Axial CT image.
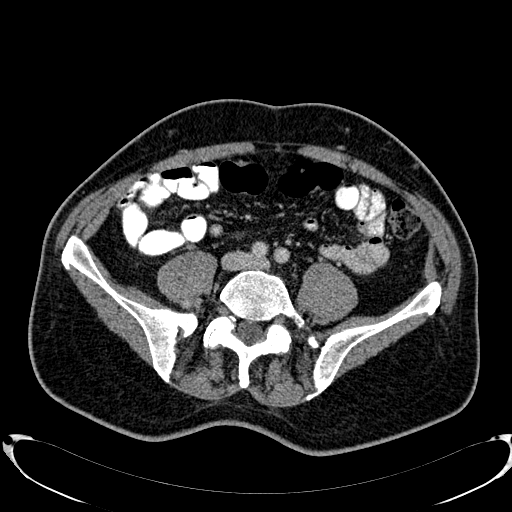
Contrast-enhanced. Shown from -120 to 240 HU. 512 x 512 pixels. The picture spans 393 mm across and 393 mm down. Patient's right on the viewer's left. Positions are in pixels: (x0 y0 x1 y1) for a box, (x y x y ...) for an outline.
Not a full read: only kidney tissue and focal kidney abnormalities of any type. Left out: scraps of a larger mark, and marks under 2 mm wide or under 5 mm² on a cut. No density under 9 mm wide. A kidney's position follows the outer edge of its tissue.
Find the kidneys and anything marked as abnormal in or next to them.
No kidney is on this slice, which lies about 3 cm below the level of the kidneys.